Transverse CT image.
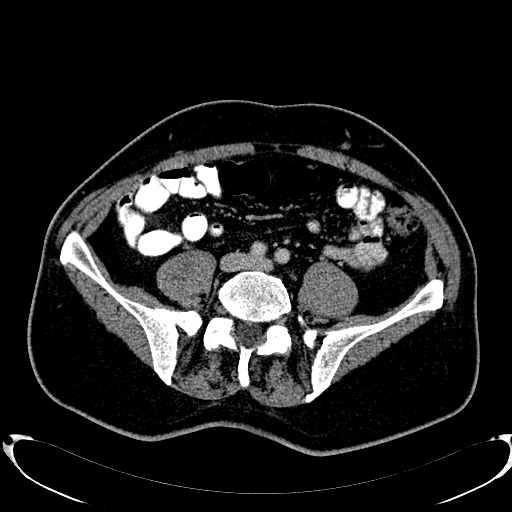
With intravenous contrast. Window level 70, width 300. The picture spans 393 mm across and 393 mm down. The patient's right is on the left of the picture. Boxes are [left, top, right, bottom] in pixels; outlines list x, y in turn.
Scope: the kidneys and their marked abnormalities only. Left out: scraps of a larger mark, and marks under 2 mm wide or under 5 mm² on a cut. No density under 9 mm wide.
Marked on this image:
The slice lies below the level of the kidneys, by about 4 cm; no kidney tissue is cut.